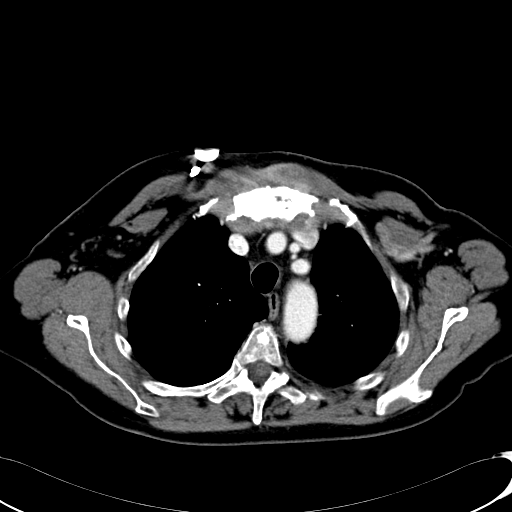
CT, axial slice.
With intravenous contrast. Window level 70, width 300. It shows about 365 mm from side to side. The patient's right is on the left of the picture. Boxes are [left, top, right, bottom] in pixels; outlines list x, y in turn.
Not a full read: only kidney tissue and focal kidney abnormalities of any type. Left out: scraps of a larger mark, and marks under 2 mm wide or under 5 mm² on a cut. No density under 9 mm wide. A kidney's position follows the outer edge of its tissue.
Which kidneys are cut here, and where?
This slice is about 18 cm above the level of the kidneys and shows no kidney.
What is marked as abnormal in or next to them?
None.